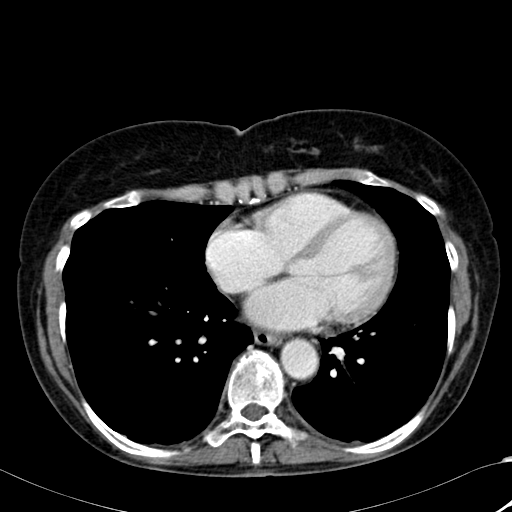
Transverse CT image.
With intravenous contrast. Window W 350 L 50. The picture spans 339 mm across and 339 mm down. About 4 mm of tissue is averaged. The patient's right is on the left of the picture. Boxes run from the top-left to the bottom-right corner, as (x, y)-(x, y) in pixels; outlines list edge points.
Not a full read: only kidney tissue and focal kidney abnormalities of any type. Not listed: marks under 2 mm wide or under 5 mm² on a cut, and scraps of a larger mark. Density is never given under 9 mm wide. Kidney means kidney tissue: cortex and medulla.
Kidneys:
This slice is about 9 cm above the level of the kidney and shows no kidney.